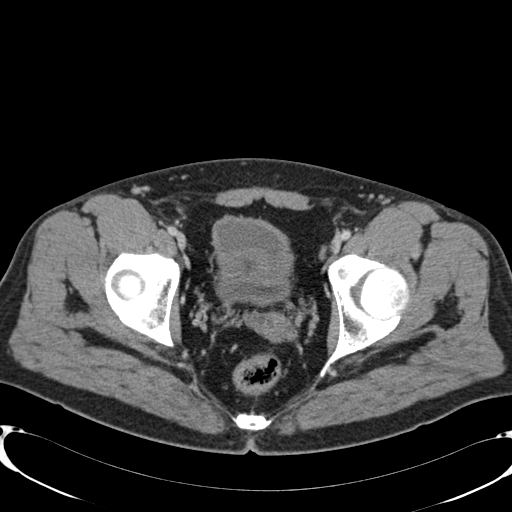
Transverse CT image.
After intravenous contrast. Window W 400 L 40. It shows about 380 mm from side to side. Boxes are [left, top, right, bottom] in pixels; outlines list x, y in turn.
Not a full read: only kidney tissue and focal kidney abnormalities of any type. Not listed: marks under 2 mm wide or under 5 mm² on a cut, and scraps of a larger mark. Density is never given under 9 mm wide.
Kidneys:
This slice is roughly 20 cm below the level of the kidneys and shows no kidney.